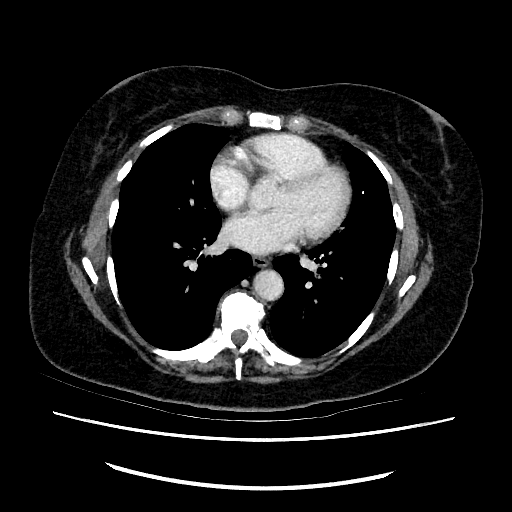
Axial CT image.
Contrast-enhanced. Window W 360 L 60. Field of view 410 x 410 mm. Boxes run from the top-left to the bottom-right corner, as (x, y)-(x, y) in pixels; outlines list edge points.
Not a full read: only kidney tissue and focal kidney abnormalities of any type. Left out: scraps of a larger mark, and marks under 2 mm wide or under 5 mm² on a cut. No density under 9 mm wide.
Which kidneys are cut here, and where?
This slice is about 10 cm above the level of the kidneys and shows no kidney.
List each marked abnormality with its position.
None.